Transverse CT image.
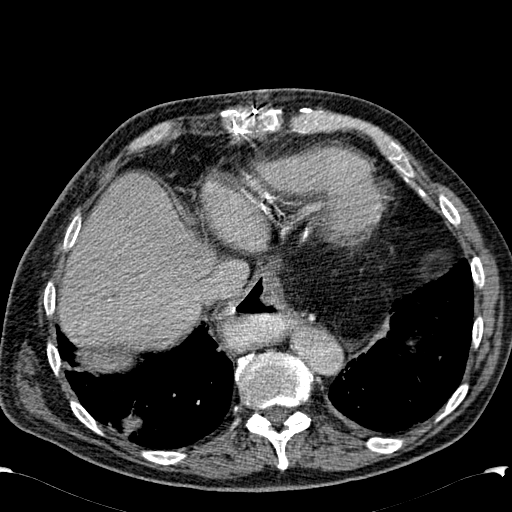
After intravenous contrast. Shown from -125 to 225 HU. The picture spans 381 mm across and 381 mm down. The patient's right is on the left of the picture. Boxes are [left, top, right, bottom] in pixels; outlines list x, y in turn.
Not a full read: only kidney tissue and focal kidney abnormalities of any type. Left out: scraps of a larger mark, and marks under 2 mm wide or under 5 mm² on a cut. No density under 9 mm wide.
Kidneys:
No kidney is on this slice, which lies about 5 cm above the level of the kidneys.